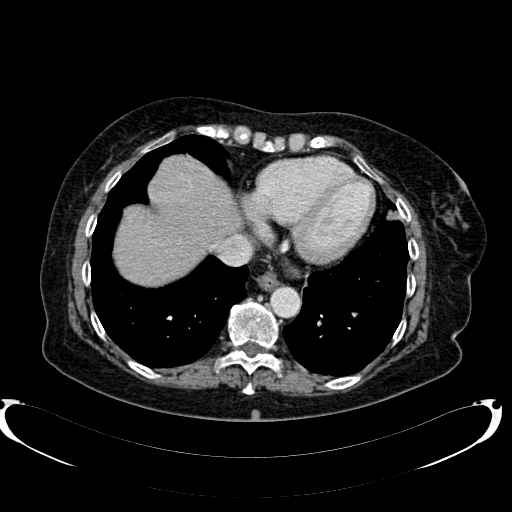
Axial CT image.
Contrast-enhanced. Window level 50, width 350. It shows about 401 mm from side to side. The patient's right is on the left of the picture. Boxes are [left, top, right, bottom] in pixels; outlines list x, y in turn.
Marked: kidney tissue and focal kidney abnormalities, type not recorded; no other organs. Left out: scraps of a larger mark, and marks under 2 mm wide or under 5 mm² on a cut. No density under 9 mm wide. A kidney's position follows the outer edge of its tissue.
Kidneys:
The slice lies above the level of the kidneys, by about 5 cm; no kidney tissue is cut.